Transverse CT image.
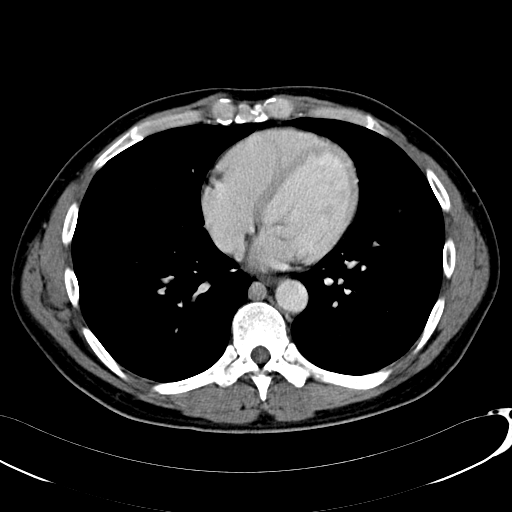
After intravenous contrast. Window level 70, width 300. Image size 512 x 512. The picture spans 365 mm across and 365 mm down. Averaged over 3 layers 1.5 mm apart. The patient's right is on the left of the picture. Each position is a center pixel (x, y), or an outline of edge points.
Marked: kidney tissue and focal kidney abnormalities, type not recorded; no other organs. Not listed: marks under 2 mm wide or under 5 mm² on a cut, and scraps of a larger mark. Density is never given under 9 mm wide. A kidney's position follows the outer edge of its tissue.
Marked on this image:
This slice is roughly 10 cm above the level of the kidneys and shows no kidney.